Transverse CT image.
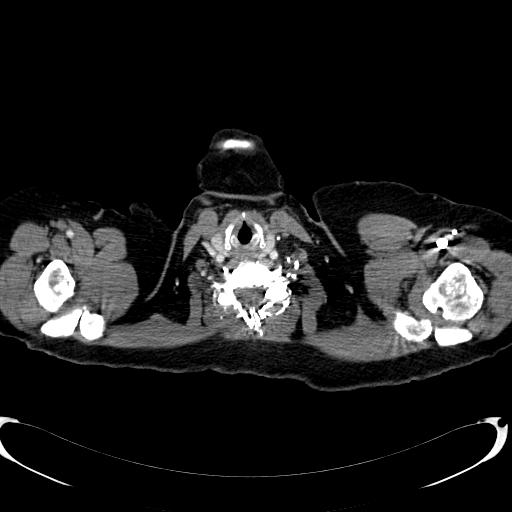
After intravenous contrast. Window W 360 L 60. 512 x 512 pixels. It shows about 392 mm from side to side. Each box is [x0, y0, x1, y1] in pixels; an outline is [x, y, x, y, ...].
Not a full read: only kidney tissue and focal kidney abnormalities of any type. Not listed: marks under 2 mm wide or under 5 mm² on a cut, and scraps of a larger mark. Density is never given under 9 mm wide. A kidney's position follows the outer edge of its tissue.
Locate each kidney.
The slice lies above the level of the kidneys, by roughly 31 cm; no kidney tissue is cut.
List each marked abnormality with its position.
None.